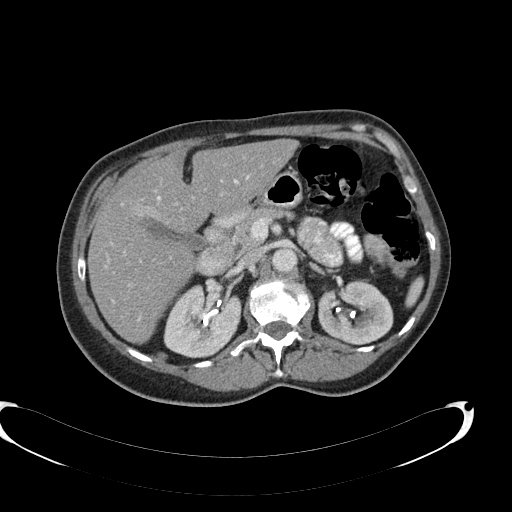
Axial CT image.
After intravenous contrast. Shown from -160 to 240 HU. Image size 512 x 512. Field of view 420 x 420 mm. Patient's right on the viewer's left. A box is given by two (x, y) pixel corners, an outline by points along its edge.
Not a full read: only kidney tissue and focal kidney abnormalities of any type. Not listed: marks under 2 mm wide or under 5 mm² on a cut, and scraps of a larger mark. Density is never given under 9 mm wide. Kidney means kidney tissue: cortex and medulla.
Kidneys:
Right kidney tissue: (163, 285)-(242, 359), at the level of its mid portion. Left kidney (316, 280)-(395, 347).
No focal abnormality is marked in either kidney on this image.